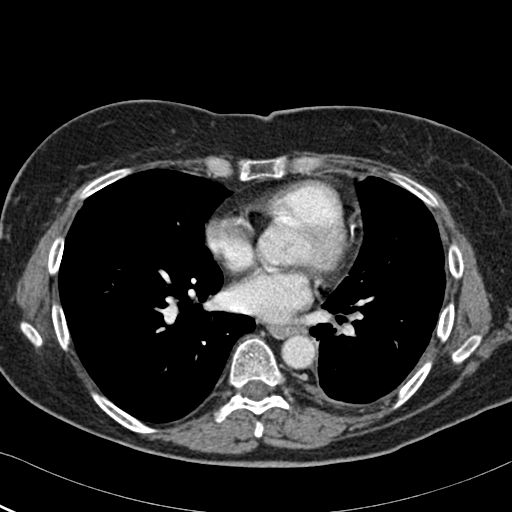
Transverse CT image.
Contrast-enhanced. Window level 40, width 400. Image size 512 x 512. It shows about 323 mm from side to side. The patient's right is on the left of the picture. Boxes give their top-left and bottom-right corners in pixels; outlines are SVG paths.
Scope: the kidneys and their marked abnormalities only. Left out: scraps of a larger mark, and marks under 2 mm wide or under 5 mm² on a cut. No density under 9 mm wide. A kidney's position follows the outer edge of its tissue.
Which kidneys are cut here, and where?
No kidney is on this slice, which lies about 12 cm above the level of the kidneys.
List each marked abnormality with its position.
None.